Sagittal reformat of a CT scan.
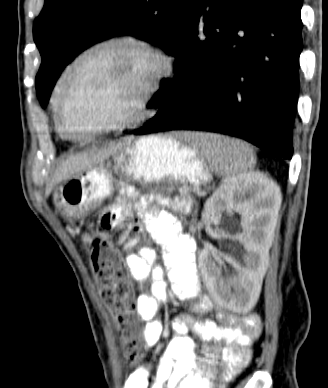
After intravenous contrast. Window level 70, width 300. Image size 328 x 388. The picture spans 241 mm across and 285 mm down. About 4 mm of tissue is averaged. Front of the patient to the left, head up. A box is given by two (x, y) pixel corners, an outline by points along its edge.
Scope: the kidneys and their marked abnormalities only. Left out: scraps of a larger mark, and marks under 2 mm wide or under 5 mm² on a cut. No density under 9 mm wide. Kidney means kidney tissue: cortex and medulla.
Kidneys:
Left kidney tissue: outline (255, 170) (267, 174) (278, 185) (281, 191) (282, 202) (278, 215) (278, 227) (257, 304) (247, 313) (236, 313) (217, 304) (207, 288) (205, 280) (199, 269) (198, 259) (200, 253) (209, 253) (212, 254) (221, 266) (225, 269) (229, 269) (233, 265) (243, 252) (243, 249) (239, 245) (236, 237) (236, 231) (240, 222) (239, 218) (234, 212) (232, 211) (224, 217) (222, 223) (216, 226) (205, 221) (202, 215) (208, 199) (219, 186) (236, 175) (243, 172).
No lesion is recorded in the left kidney on this cut.